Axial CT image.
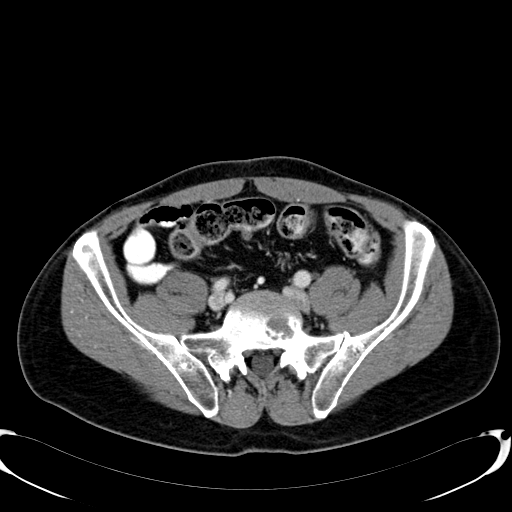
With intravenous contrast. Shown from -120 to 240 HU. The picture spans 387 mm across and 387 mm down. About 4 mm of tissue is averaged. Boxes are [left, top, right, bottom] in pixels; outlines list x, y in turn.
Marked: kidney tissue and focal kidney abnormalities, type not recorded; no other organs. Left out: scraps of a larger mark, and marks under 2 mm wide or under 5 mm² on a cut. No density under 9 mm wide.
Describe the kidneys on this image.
The slice lies below the level of the kidney, by roughly 12 cm; no kidney tissue is cut.